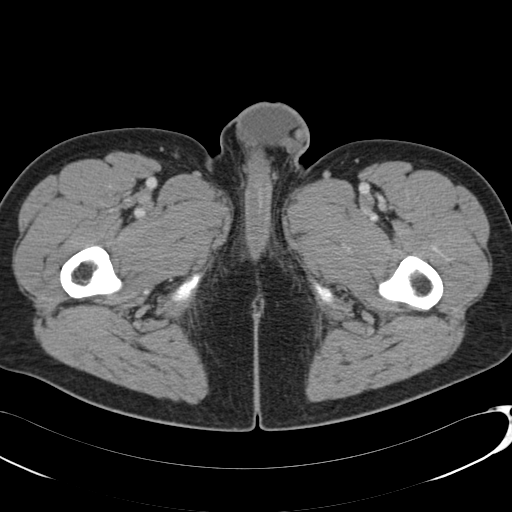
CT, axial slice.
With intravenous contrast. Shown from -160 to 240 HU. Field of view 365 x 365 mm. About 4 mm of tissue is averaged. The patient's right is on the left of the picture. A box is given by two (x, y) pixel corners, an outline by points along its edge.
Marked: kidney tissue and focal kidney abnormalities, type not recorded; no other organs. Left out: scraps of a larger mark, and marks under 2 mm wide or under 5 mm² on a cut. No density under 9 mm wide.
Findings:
The slice lies below the level of the kidneys, by roughly 27 cm; no kidney tissue is cut.